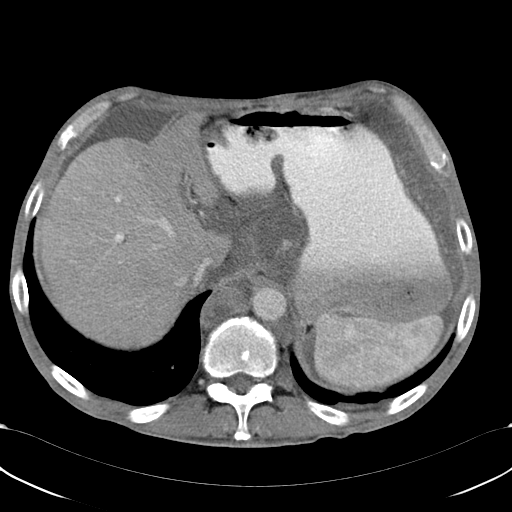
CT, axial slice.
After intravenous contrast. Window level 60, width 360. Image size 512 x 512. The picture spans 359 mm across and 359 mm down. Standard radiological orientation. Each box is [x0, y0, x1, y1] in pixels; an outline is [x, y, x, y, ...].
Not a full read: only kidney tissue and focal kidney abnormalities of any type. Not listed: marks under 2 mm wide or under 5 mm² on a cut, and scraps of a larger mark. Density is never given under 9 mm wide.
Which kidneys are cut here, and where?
No kidney is on this slice, which lies roughly 5 cm above the level of the kidney.
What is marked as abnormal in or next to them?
None.